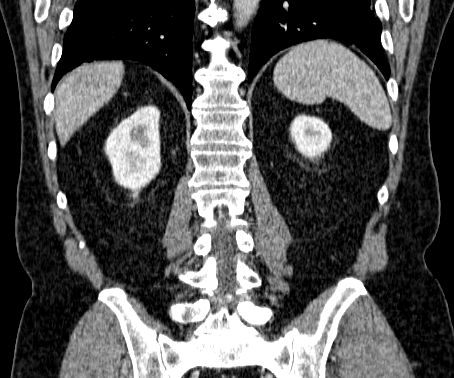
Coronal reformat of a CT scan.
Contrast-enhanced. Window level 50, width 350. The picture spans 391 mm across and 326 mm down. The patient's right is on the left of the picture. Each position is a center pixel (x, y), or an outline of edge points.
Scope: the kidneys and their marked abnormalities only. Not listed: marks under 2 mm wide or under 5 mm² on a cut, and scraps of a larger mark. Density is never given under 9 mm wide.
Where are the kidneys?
Right kidney tissue: outline (148, 105) (154, 106) (159, 112) (160, 167) (159, 171) (149, 183) (147, 183) (145, 186) (138, 190) (134, 190) (128, 186) (124, 186) (116, 179) (106, 146) (111, 132) (123, 120) (133, 113) (135, 113) (141, 106). Left kidney tissue: outline (303, 113) (307, 115) (312, 115) (314, 117) (318, 117) (328, 125) (329, 129) (332, 132) (331, 144) (327, 150) (317, 158) (310, 158) (306, 155) (303, 155) (298, 150) (291, 136) (292, 122) (298, 115) (301, 115).
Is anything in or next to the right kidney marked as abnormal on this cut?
No. No lesion is recorded in the right kidney on this cut.
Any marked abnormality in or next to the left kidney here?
No. The left kidney shows no marked lesion here.